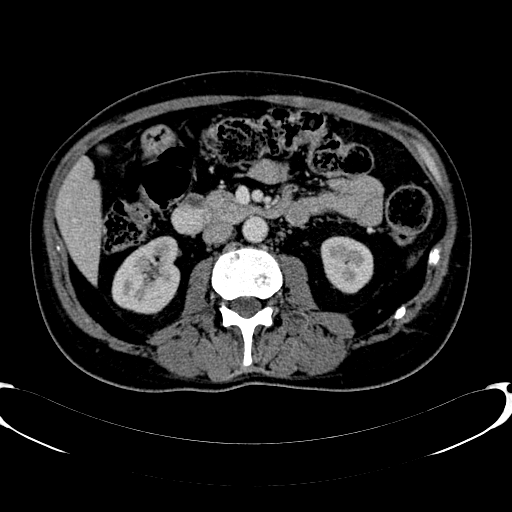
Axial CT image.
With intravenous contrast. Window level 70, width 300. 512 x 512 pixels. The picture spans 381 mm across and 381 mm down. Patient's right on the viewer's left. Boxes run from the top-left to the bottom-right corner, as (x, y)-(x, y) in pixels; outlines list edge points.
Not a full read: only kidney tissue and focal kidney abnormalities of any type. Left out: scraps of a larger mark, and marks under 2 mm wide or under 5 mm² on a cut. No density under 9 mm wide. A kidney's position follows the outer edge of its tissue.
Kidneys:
Right kidney (110, 235)-(183, 315). Left kidney tissue: (319, 234)-(376, 295), at the level of its lower pole.
No focal abnormality is marked in either kidney on this image.